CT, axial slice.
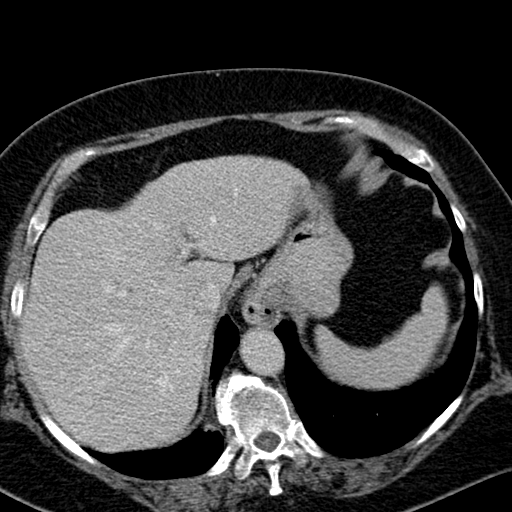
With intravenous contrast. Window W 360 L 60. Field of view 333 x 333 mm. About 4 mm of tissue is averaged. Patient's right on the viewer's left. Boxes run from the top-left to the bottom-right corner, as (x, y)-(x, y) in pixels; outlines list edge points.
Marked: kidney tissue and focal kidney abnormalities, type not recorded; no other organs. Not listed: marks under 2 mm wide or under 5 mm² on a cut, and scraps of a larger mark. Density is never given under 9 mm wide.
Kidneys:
The slice lies above the level of the kidneys, by about 3 cm; no kidney tissue is cut.